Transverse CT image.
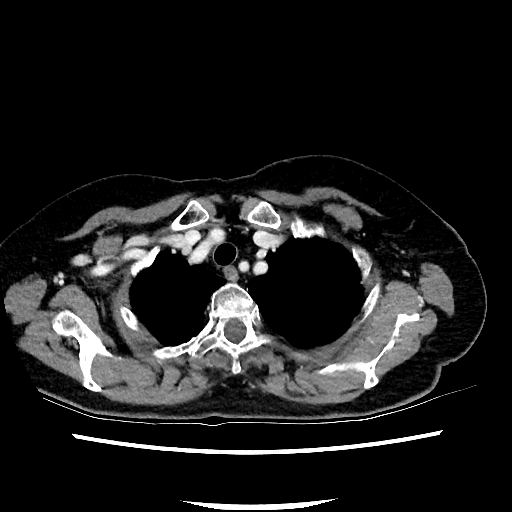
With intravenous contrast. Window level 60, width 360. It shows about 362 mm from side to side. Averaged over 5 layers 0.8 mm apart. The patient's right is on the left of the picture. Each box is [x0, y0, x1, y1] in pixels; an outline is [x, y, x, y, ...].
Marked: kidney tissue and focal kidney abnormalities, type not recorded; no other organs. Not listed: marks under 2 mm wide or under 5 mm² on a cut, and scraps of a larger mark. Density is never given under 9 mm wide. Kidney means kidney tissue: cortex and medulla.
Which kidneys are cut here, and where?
No kidney is on this slice, which lies roughly 24 cm above the level of the kidneys.
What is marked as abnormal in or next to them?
None.